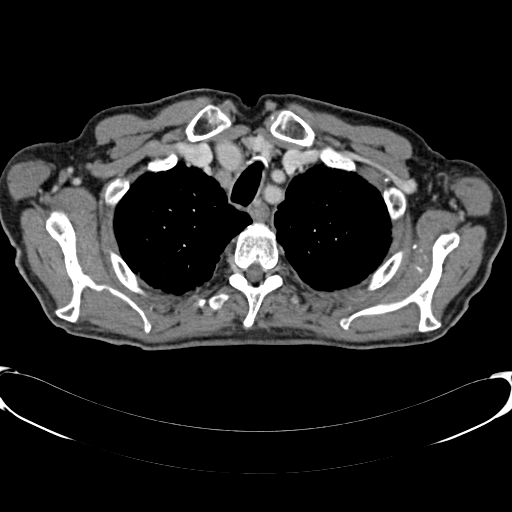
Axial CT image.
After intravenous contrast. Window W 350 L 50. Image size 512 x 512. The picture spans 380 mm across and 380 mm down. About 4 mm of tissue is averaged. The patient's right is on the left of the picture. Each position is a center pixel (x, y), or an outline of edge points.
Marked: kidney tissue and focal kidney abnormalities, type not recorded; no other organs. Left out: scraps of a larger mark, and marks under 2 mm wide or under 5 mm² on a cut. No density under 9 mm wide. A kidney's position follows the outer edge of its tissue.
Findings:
No kidney is on this slice, which lies about 24 cm above the level of the kidneys.